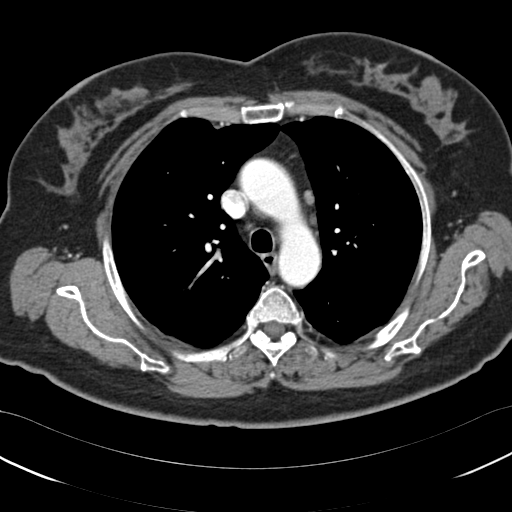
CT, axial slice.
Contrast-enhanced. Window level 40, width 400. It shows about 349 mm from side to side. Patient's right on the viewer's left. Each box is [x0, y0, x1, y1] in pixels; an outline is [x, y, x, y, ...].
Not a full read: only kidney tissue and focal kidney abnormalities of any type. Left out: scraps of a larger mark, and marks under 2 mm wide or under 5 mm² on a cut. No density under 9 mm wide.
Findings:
The slice lies above the level of the kidneys, by roughly 15 cm; no kidney tissue is cut.